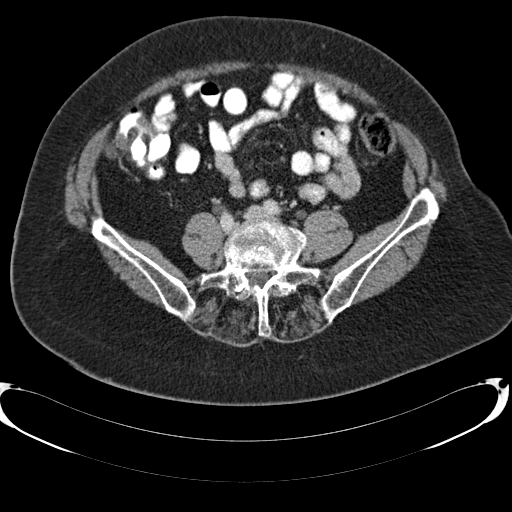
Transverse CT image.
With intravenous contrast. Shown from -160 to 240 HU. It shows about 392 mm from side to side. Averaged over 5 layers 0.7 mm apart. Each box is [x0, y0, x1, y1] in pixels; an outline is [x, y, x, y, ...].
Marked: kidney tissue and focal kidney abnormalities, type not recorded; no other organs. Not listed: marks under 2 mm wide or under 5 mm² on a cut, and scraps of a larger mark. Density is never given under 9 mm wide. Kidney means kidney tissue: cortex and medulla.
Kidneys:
This slice is roughly 4 cm below the level of the kidneys and shows no kidney.